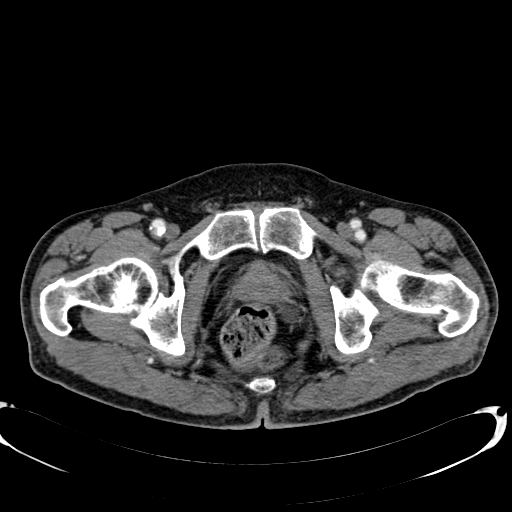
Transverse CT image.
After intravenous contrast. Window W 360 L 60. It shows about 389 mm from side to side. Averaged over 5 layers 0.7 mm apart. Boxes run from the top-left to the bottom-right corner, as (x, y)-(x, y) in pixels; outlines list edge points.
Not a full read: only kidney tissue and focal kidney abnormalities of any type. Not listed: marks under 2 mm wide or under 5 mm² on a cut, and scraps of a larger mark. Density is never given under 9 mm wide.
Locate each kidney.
The slice lies below the level of the kidney, by about 19 cm; no kidney tissue is cut.
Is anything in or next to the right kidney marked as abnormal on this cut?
No.
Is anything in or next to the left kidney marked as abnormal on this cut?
No.